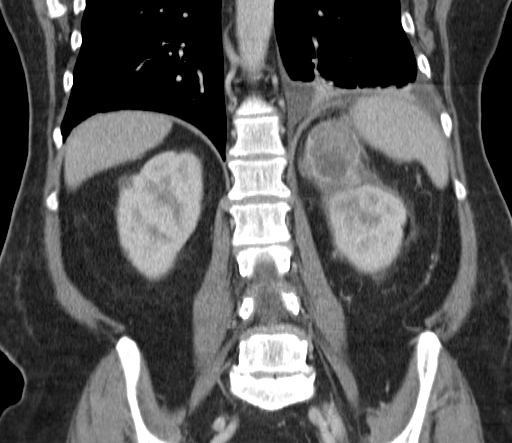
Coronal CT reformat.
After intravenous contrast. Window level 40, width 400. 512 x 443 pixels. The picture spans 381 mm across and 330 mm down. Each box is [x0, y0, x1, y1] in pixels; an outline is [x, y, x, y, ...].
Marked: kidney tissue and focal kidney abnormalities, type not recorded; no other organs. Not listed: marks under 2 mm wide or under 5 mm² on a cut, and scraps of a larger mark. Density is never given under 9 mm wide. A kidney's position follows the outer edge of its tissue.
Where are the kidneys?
Right kidney tissue: outline [164, 151, 174, 151, 178, 154, 187, 151, 198, 159, 201, 167, 203, 186, 201, 211, 194, 232, 190, 235, 177, 254, 176, 259, 171, 267, 164, 275, 157, 279, 152, 279, 143, 273, 133, 263, 122, 246, 118, 224, 118, 208, 122, 191, 125, 189, 129, 189, 133, 185, 134, 177, 141, 172, 144, 166, 151, 159]. Left kidney [326, 183, 409, 275].
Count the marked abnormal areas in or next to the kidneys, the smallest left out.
Two.
- Focal abnormality of the right kidney, lateral upper third, 13 mm, at [118, 174, 135, 190]; attenuation near 30 HU, hypodense to the adjacent parenchyma (125 HU).
- 50 mm mass next to the left kidney, outline [331, 120, 346, 121, 356, 135, 362, 148, 360, 169, 358, 173, 344, 185, 326, 185, 319, 183, 312, 172, 307, 151, 308, 137, 311, 132, 319, 123]; more likely arising from the adrenal gland than from the kidney; mean about 50 HU, lower than the kidney tissue beside it (about 90 HU).